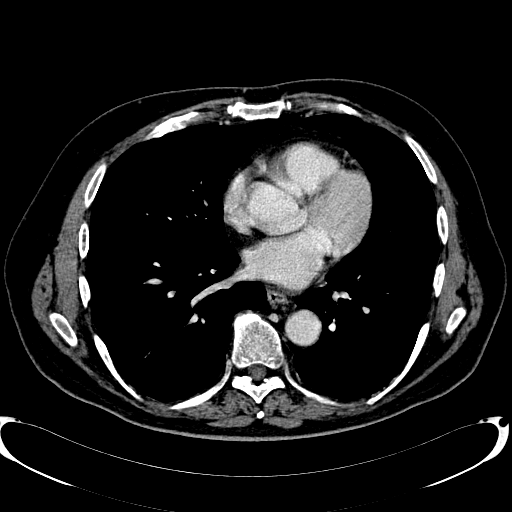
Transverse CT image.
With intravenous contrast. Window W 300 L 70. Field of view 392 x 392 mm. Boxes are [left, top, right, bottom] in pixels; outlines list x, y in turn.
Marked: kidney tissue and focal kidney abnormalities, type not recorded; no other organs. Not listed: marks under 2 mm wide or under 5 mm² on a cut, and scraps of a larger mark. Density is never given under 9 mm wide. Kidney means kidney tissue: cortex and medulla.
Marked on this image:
This slice is roughly 11 cm above the level of the kidneys and shows no kidney.